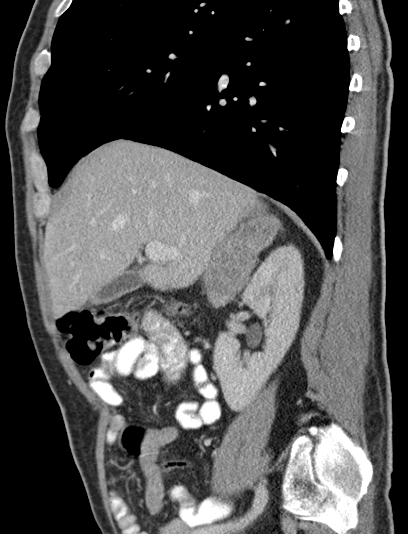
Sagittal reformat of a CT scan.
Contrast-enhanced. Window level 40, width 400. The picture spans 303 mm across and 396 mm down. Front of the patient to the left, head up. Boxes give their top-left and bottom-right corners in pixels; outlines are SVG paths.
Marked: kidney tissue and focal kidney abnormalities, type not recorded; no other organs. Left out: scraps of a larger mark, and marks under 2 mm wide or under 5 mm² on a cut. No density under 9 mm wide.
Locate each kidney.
Right kidney tissue: x1=211 y1=244 x2=306 y2=413.
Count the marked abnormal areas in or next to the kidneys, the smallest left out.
None.
No focal lesion is recorded in the right kidney on this cut.